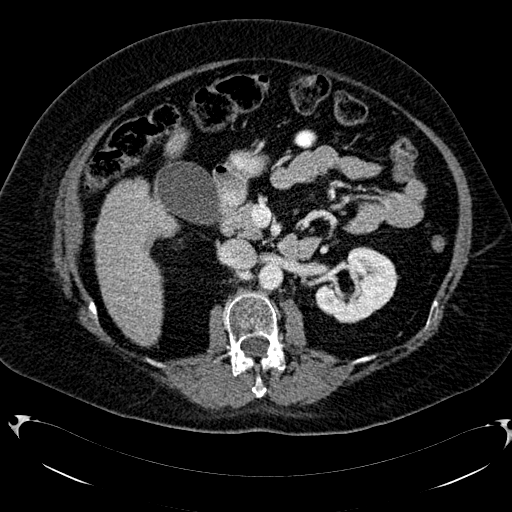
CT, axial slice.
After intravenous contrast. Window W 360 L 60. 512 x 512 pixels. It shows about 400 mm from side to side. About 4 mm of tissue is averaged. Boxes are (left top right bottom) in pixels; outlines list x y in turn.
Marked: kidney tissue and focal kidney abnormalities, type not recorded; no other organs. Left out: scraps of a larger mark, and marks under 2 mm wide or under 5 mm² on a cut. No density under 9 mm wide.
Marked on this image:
This cut lies at the very end of the right kidney. Left kidney (314 246 398 325).